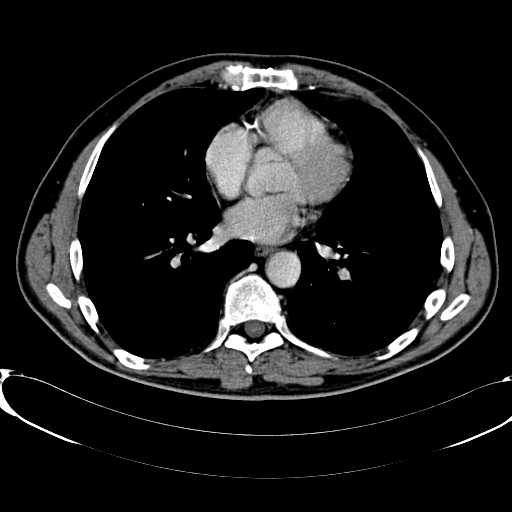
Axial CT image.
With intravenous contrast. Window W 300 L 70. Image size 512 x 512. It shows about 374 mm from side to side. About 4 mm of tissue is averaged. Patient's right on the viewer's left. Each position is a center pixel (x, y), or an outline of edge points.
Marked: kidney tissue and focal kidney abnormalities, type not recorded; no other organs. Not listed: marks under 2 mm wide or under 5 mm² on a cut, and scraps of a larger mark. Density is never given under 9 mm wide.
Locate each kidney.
This slice is roughly 10 cm above the level of the kidneys and shows no kidney.
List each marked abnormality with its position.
None.